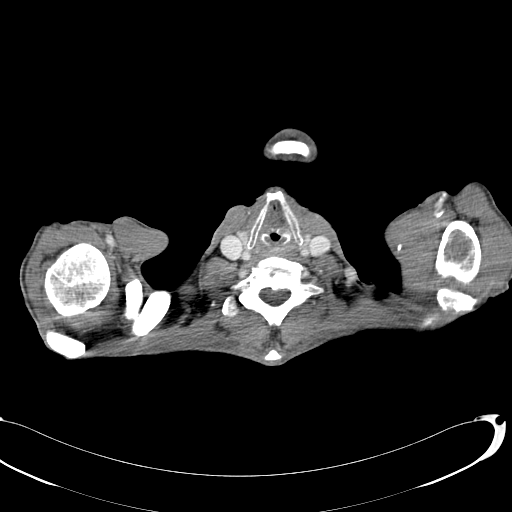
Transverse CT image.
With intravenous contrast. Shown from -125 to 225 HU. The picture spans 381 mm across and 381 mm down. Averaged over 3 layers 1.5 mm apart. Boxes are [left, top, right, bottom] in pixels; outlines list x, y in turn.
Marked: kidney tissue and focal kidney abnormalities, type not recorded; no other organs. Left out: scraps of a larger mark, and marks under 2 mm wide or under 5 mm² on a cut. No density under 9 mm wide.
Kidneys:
This slice is about 35 cm above the level of the kidney and shows no kidney.